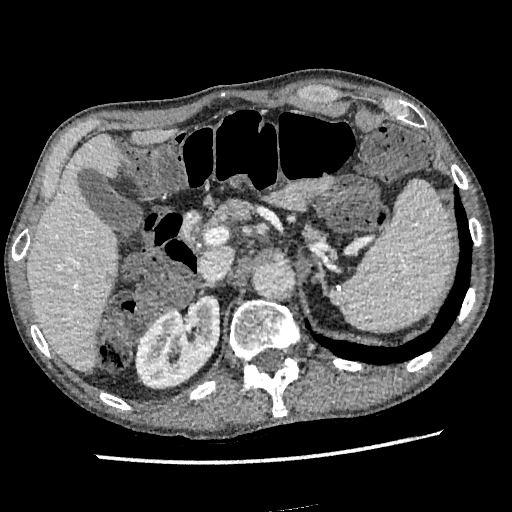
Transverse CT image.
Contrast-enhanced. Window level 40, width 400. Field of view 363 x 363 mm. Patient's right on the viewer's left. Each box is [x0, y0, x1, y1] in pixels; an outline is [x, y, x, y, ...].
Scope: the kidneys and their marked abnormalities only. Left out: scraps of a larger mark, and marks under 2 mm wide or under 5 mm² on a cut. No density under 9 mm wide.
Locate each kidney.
Right kidney tissue: [133, 294, 222, 391], at the level of its mid portion. No left kidney on this image.
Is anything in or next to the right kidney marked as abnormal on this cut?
No. No focal lesion is recorded in the right kidney on this cut.
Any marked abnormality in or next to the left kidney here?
No.